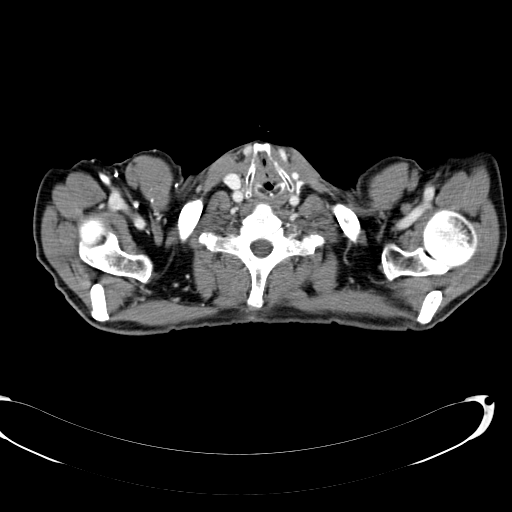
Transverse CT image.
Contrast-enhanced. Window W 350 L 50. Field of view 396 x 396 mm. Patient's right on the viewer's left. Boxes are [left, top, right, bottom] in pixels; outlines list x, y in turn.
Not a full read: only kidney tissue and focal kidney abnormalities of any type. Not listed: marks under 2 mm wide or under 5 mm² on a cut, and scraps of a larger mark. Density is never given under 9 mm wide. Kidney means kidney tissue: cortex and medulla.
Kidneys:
The slice lies above the level of the kidney, by roughly 28 cm; no kidney tissue is cut.